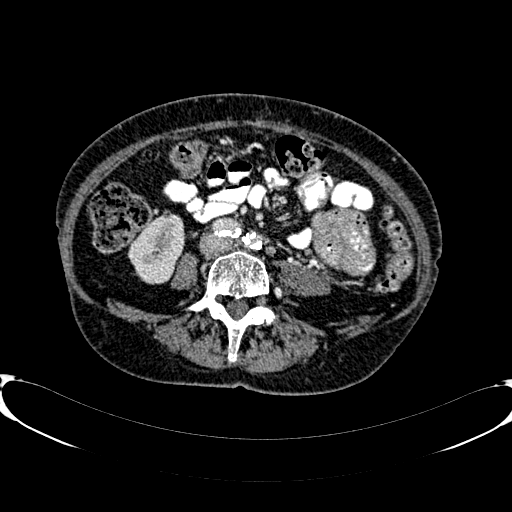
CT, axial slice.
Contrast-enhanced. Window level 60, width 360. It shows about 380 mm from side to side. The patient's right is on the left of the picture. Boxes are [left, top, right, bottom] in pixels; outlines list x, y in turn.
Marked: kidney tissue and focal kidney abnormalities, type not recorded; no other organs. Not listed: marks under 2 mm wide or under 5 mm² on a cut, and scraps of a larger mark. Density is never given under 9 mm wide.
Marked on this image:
The right renal parenchyma is at [127, 212, 187, 285]; the slice crosses its lower pole. There is no left kidney.
[{"finding": "lesion", "kidney": "right", "notes": "smaller than 5 mm in this plane", "location": "[164, 213, 171, 219]"}]